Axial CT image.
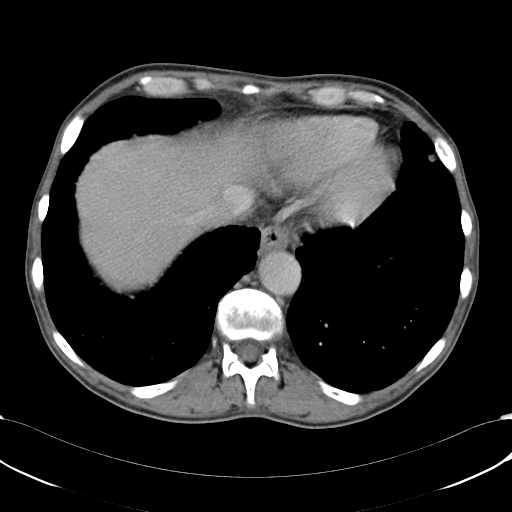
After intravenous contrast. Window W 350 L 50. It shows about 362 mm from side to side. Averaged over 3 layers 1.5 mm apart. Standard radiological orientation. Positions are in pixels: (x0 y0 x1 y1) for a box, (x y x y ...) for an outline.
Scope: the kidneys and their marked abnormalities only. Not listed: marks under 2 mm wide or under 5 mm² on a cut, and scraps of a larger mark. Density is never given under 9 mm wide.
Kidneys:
The slice lies above the level of the kidneys, by about 3 cm; no kidney tissue is cut.